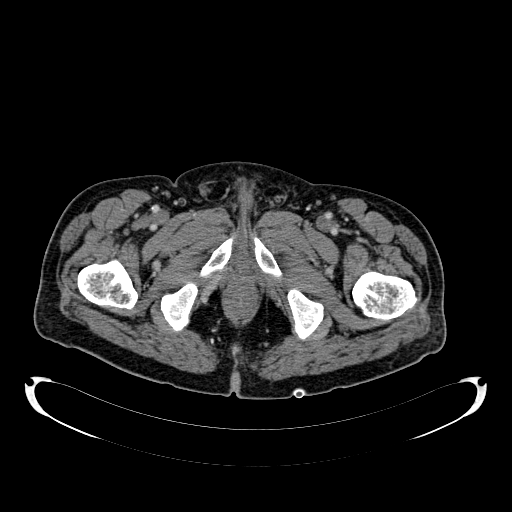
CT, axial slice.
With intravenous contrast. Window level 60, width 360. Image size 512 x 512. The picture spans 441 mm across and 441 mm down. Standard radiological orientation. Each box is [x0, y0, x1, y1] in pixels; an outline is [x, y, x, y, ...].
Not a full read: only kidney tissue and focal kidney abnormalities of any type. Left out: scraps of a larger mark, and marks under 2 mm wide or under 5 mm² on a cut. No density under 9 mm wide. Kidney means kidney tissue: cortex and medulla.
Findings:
This slice is about 16 cm below the level of the kidneys and shows no kidney.